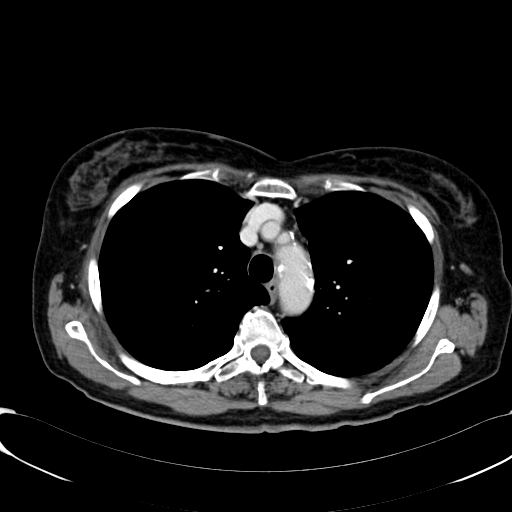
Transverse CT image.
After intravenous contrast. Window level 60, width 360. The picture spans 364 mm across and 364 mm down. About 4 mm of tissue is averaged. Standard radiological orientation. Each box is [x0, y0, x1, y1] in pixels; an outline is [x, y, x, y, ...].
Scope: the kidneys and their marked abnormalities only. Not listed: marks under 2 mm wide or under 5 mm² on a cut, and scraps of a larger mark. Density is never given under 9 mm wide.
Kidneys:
No kidney is on this slice, which lies roughly 21 cm above the level of the kidneys.